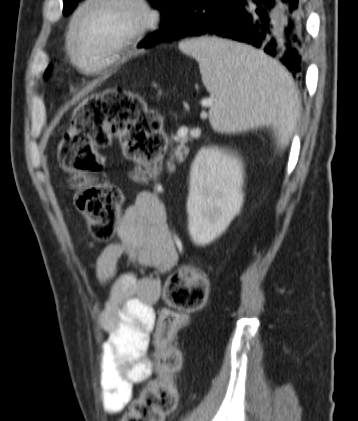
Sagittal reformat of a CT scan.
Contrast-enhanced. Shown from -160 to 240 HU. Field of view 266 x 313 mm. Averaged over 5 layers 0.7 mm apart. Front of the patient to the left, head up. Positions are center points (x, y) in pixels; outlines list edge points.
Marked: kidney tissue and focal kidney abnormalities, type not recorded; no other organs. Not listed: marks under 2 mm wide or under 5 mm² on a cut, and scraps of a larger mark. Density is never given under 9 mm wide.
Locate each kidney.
Left kidney tissue: outline (209, 145) (216, 145) (223, 149) (231, 149) (238, 153) (242, 158) (244, 172) (246, 174) (246, 181) (244, 183) (244, 203) (240, 213) (234, 219) (234, 221) (231, 223) (227, 231) (222, 236) (208, 246) (196, 246) (192, 242) (192, 239) (188, 232) (187, 198) (189, 192) (189, 171) (196, 154) (202, 148).
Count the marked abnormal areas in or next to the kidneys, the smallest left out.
None.
No focal abnormality is marked in the left kidney on this image.